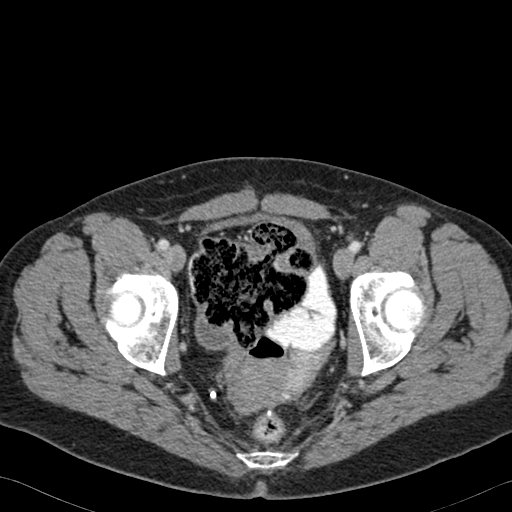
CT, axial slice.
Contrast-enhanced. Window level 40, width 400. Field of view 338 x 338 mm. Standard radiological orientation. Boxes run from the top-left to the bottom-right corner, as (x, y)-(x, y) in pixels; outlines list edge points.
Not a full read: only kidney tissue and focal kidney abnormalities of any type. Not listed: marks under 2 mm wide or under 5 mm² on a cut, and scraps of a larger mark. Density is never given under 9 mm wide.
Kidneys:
The slice lies below the level of the kidneys, by about 14 cm; no kidney tissue is cut.